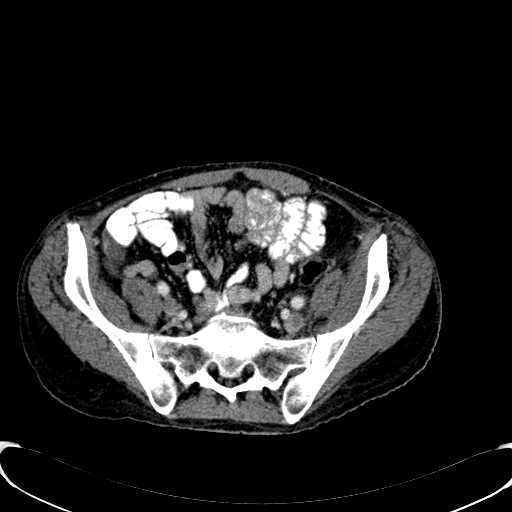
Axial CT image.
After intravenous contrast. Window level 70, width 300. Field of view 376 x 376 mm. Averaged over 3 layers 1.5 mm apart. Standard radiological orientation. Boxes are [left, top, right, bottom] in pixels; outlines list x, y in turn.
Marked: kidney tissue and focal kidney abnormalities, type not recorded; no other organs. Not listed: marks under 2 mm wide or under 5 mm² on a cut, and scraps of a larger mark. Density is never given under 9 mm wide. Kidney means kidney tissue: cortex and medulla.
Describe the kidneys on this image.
No kidney is on this slice, which lies about 8 cm below the level of the kidneys.